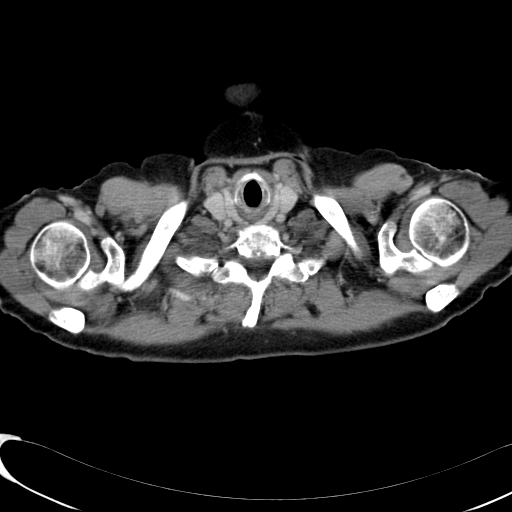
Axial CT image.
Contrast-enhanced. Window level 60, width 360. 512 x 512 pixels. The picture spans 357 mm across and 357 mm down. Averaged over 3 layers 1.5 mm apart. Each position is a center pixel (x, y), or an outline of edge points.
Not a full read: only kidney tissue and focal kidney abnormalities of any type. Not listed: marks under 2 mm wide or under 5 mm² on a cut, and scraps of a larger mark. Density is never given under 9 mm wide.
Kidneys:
No kidney is on this slice, which lies roughly 26 cm above the level of the kidneys.